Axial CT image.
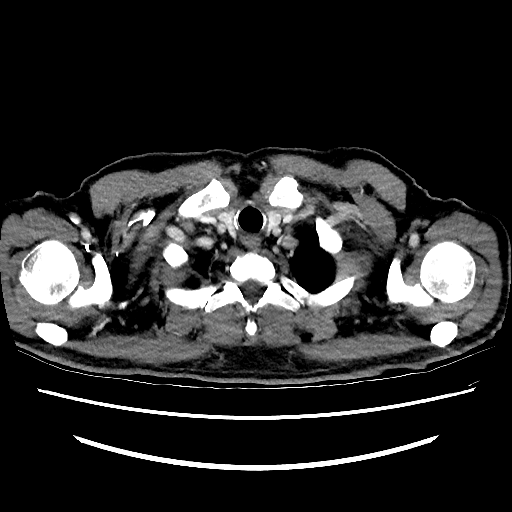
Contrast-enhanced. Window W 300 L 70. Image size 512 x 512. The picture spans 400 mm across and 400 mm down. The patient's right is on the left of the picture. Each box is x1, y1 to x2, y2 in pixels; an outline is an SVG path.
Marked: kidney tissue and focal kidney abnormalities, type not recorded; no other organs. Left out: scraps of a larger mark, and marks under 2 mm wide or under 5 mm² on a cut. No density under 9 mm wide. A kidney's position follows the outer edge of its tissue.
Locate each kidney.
This slice is roughly 23 cm above the level of the kidneys and shows no kidney.
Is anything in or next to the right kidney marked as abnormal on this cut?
No.
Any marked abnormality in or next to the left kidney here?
No.